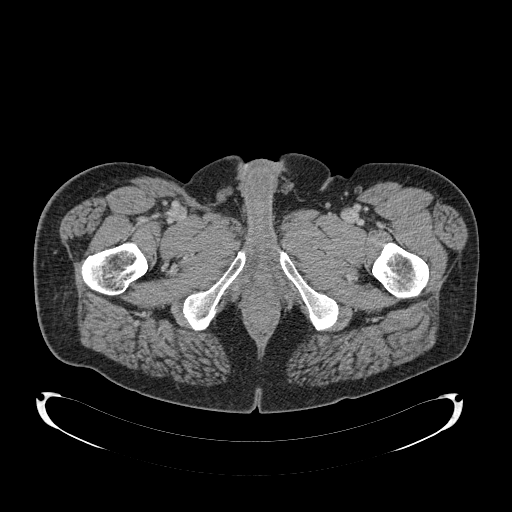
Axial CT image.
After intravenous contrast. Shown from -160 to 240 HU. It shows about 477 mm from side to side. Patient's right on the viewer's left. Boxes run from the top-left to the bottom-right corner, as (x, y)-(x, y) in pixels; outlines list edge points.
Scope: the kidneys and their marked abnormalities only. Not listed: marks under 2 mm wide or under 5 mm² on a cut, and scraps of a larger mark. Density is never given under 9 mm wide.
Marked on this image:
The slice lies below the level of the kidneys, by about 25 cm; no kidney tissue is cut.